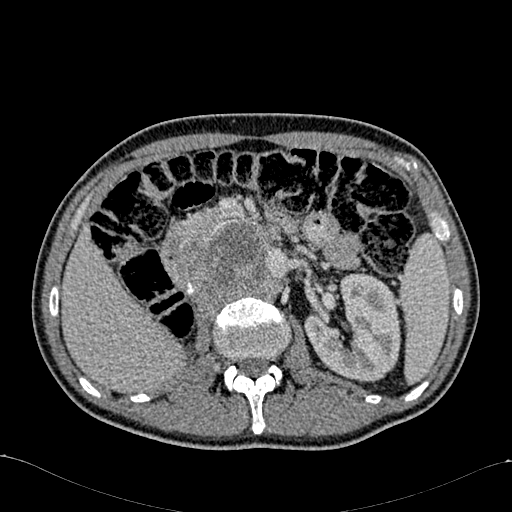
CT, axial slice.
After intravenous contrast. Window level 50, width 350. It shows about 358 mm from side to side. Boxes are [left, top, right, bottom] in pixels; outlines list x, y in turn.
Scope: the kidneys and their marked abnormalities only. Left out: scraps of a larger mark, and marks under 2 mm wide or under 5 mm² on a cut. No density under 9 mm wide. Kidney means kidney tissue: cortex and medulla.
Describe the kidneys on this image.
The right kidney is absent. Left kidney tissue: outline [358, 273, 360, 275, 376, 277, 381, 282, 385, 283, 392, 292, 393, 303, 396, 306, 396, 311, 398, 312, 400, 328, 400, 348, 398, 362, 393, 367, 393, 369, 387, 373, 382, 379, 376, 380, 375, 382, 363, 382, 362, 380, 345, 378, 344, 376, 339, 375, 338, 373, 333, 372, 331, 369, 329, 369, 322, 362, 322, 360, 319, 358, 315, 350, 313, 349, 312, 344, 307, 339, 305, 329, 305, 320, 307, 317, 310, 315, 320, 316, 328, 323, 330, 328, 339, 330, 340, 341, 347, 349, 350, 348, 352, 343, 355, 341, 355, 331, 350, 325, 348, 318, 346, 317, 345, 301, 343, 300, 342, 288, 340, 287, 340, 282, 342, 281, 343, 277, 349, 275, 357, 275].
The left kidney shows no marked focal abnormality here.